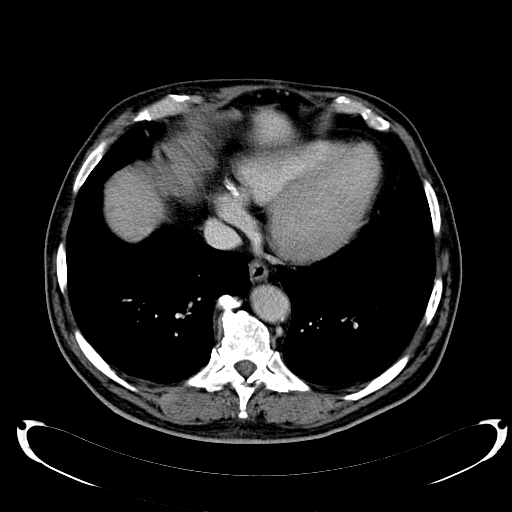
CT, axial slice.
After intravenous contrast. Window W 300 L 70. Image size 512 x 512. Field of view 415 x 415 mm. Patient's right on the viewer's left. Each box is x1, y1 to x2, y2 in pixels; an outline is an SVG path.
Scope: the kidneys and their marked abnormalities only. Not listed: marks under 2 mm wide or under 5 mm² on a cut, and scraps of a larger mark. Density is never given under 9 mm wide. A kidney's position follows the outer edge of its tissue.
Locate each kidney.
This slice is roughly 9 cm above the level of the kidneys and shows no kidney.
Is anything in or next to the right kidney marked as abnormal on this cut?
No.
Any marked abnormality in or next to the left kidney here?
No.